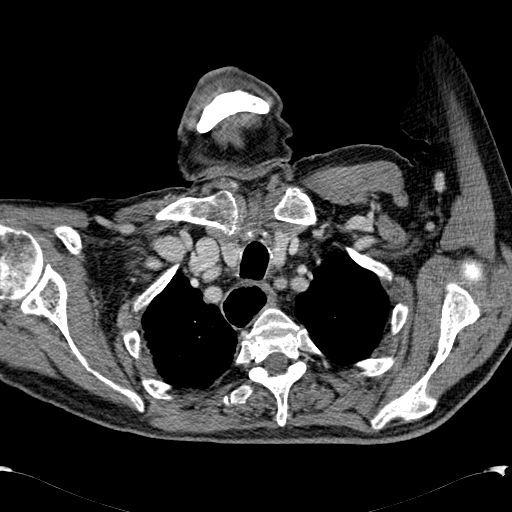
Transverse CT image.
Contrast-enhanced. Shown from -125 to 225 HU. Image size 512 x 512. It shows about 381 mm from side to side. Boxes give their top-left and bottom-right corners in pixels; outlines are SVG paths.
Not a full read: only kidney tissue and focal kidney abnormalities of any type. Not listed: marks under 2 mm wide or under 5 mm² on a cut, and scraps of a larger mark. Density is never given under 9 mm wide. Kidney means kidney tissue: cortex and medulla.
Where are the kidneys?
This slice is about 23 cm above the level of the kidneys and shows no kidney.
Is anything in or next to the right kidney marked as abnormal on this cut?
No.
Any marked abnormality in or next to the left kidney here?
No.